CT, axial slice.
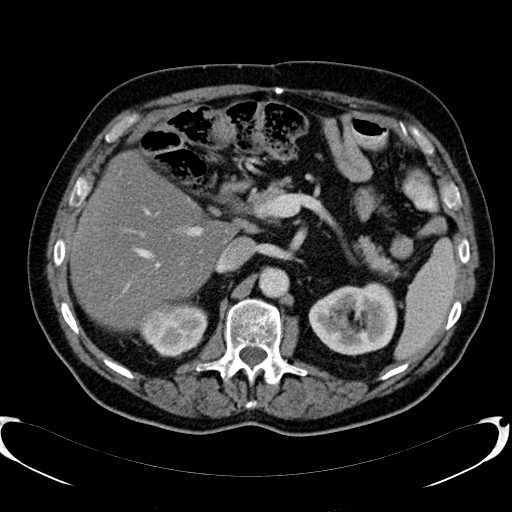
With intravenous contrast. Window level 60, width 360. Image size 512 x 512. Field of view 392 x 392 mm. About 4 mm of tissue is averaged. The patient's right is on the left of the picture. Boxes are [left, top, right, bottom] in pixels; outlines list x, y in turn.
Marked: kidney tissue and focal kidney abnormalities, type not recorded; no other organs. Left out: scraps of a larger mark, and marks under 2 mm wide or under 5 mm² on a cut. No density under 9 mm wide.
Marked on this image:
Right kidney tissue: outline [182, 304, 191, 304, 192, 306, 200, 308, 205, 313, 206, 320, 208, 321, 208, 324, 206, 325, 205, 332, 202, 335, 199, 344, 193, 347, 192, 349, 184, 351, 182, 354, 177, 355, 176, 357, 162, 357, 155, 350, 155, 348, 152, 345, 148, 344, 142, 337, 141, 323, 152, 313, 159, 309, 165, 308, 166, 310, 170, 311, 173, 310, 175, 307, 181, 306], at the level of its upper third. Left kidney tissue: outline [370, 283, 379, 283, 380, 285, 387, 287, 391, 291, 394, 303, 396, 304, 397, 321, 396, 328, 394, 329, 391, 341, 388, 343, 388, 345, 382, 347, 381, 349, 369, 351, 368, 353, 363, 354, 344, 354, 338, 353, 337, 351, 330, 349, 313, 332, 311, 322, 309, 320, 309, 314, 313, 304, 318, 302, 320, 299, 324, 298, 330, 293, 332, 293, 334, 290, 340, 289, 341, 287, 351, 286, 361, 289, 362, 287, 369, 285], at the level of its upper third.
No focal abnormality is recorded in either kidney on this cut.